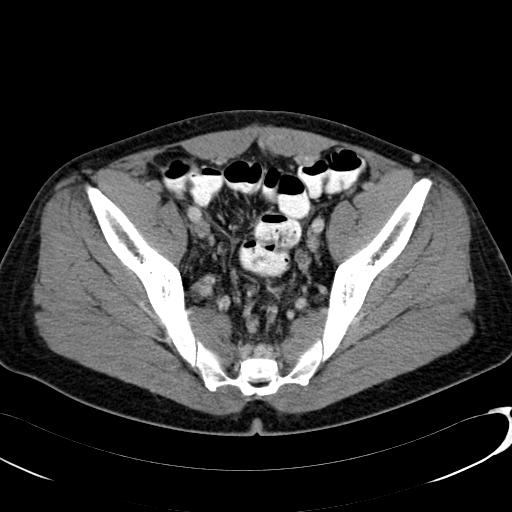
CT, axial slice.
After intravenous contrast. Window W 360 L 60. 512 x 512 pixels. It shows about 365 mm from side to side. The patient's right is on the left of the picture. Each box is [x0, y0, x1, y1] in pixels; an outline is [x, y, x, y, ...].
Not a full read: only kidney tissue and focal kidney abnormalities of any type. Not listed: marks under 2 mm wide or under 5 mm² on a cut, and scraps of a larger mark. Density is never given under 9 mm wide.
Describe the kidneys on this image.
The slice lies below the level of the kidneys, by about 14 cm; no kidney tissue is cut.